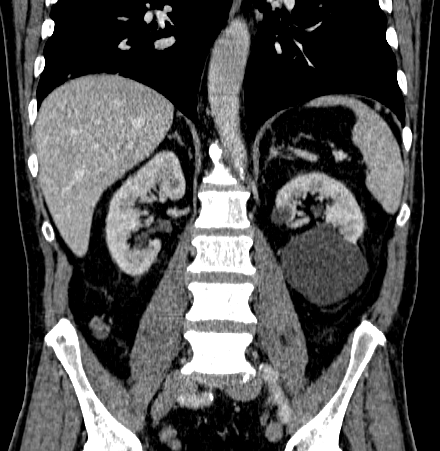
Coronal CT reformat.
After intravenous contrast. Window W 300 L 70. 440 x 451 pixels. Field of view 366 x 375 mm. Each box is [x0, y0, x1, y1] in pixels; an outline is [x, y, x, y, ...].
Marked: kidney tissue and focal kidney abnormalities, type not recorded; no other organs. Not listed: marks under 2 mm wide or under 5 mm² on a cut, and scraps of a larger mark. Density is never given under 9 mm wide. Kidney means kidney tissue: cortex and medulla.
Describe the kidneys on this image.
The right renal parenchyma is at [104, 148, 188, 279]. Left kidney tissue: outline [305, 173, 327, 173, 331, 177, 341, 182, 353, 193, 360, 207, 364, 225, 362, 235, 359, 237, 359, 247, 356, 247, 352, 242, 346, 240, 340, 233, 336, 233, 335, 229, 330, 224, 323, 224, 328, 217, 330, 204, 332, 201, 329, 197, 322, 195, 320, 193, 307, 193, 301, 197, 298, 197, 295, 205, 295, 218, 290, 224, 286, 223, 292, 215, 291, 210, 286, 206, 282, 206, 274, 209, 277, 193, 279, 192, 282, 186, 295, 175, 303, 175].
19 mm abnormality of the left kidney, medial part, at [270, 205, 293, 228]; attenuation near 10 HU, lower than the kidney tissue beside it (about 105 HU). 74 mm abnormality of the left kidney, outline [319, 224, 331, 224, 335, 228, 336, 232, 341, 233, 345, 238, 353, 242, 365, 256, 368, 268, 363, 283, 355, 292, 353, 292, 339, 303, 327, 306, 317, 306, 308, 301, 286, 281, 281, 270, 281, 251, 285, 245, 293, 236, 298, 236, 300, 234, 305, 234, 308, 231, 312, 231, 314, 229, 313, 228, 318, 227]; about 5 HU inside, close to water in density.
No abnormality is recorded in the right kidney on this cut.
Summary: two marked abnormalities; the largest, on the left, measures 74 mm.